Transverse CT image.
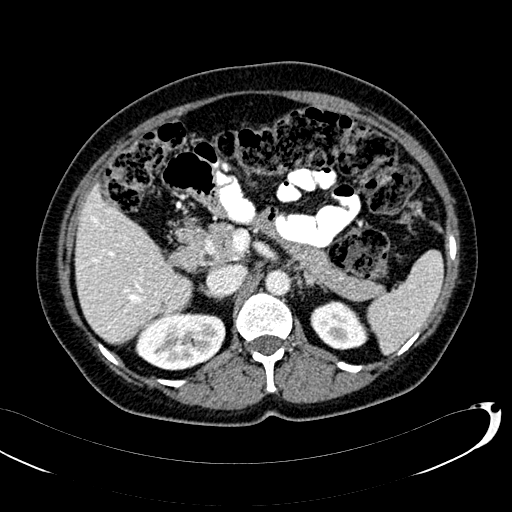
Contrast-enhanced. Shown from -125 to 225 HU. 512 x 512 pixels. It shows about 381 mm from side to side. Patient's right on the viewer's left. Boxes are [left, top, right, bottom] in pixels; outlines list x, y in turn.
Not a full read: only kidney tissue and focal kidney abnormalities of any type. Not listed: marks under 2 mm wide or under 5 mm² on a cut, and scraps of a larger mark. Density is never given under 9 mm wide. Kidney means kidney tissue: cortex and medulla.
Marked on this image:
Right kidney tissue: outline [175, 314, 180, 314, 181, 316, 184, 316, 185, 314, 195, 316, 196, 314, 200, 314, 201, 316, 214, 316, 219, 318, 224, 324, 225, 339, 222, 342, 221, 348, 218, 350, 218, 352, 215, 353, 214, 356, 209, 357, 206, 361, 201, 361, 195, 366, 188, 367, 188, 369, 184, 370, 164, 370, 163, 368, 153, 366, 143, 357, 138, 355, 137, 340, 141, 332, 153, 321, 159, 320, 160, 318, 167, 316, 174, 316], at the level of its upper third. Left kidney tissue: outline [329, 302, 341, 302, 342, 304, 347, 305, 356, 313, 356, 315, 359, 317, 360, 322, 367, 329, 367, 340, 364, 342, 364, 344, 360, 345, 359, 347, 349, 348, 349, 350, 337, 350, 325, 343, 318, 336, 316, 330, 313, 328, 312, 325, 312, 313, 314, 309, 326, 305]; the slice crosses its upper third.
No focal abnormality is marked in either kidney on this image.